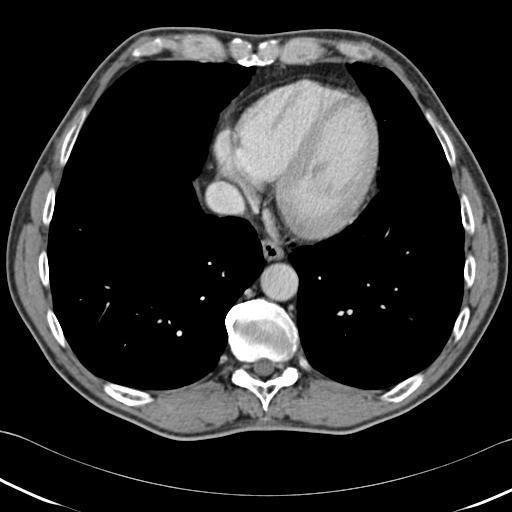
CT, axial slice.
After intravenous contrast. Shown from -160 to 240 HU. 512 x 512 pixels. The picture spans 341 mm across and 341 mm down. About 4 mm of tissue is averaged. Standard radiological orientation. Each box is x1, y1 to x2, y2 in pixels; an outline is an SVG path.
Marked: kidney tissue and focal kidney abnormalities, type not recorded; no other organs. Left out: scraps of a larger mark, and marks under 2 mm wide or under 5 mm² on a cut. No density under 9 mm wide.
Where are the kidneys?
This slice is roughly 5 cm above the level of the kidneys and shows no kidney.
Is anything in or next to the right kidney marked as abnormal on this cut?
No.
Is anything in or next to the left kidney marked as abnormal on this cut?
No.